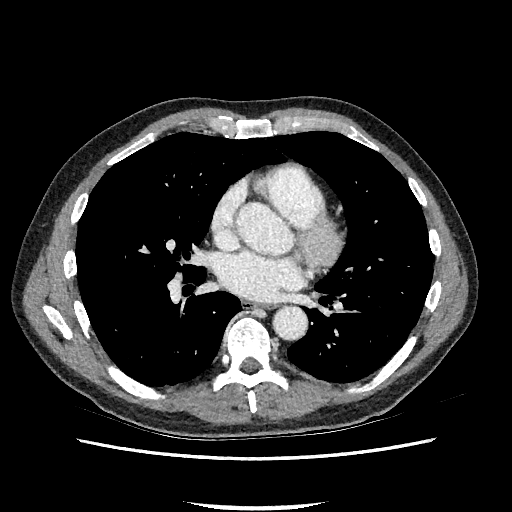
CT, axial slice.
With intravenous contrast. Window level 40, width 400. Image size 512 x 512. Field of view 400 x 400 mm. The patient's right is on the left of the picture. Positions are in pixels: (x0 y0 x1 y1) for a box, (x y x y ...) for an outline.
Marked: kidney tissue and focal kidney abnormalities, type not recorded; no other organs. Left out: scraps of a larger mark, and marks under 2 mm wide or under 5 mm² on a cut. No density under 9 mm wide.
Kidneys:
No kidney is on this slice, which lies roughly 12 cm above the level of the kidneys.